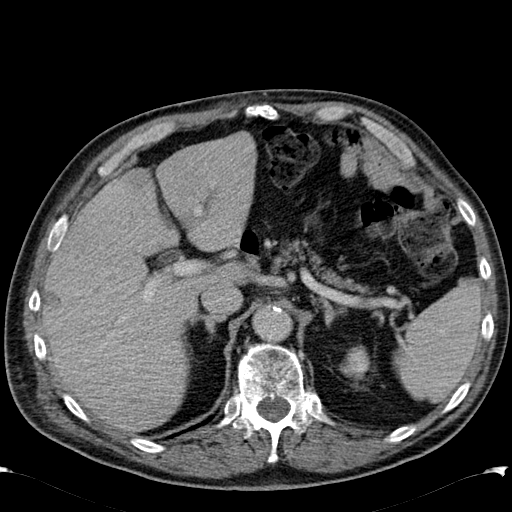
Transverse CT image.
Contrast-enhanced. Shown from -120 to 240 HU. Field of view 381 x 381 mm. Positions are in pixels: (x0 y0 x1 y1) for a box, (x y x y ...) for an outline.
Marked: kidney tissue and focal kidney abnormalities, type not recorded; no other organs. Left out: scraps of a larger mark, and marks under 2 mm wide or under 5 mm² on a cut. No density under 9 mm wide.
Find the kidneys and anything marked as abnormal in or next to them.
The right kidney is not seen on this cut. Left kidney (339 344 372 381), cut through its upper pole.
No lesion is recorded in the left kidney on this cut.